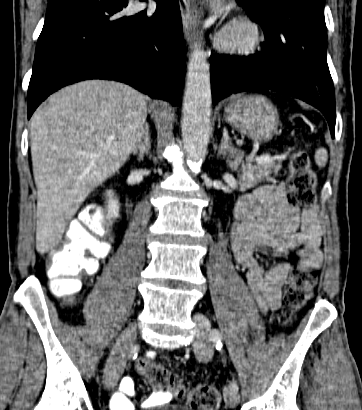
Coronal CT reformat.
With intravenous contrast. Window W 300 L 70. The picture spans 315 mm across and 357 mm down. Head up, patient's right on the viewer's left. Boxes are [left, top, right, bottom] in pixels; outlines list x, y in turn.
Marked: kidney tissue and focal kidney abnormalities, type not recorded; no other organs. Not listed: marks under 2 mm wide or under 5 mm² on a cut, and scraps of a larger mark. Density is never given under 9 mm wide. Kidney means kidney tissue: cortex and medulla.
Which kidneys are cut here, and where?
The right renal parenchyma is at [103, 189, 122, 222]. The left kidney is not seen on this cut.
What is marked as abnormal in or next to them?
No lesion is recorded in the right kidney on this cut.